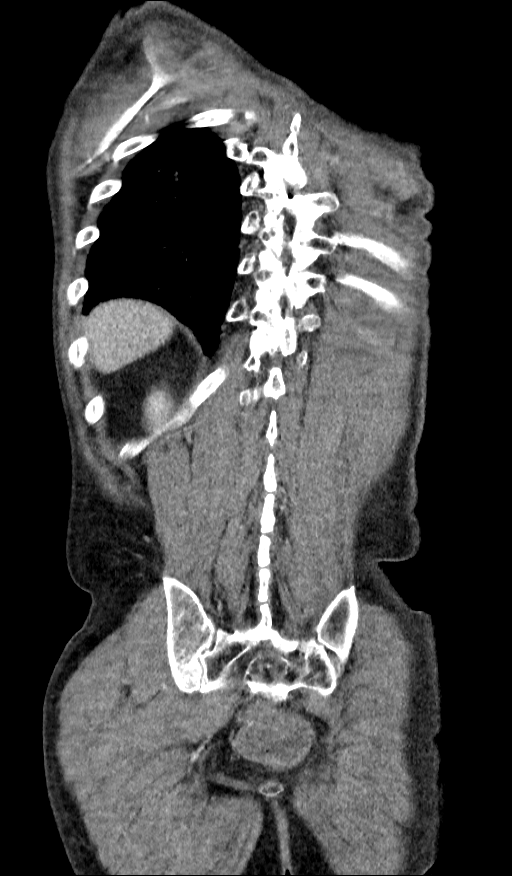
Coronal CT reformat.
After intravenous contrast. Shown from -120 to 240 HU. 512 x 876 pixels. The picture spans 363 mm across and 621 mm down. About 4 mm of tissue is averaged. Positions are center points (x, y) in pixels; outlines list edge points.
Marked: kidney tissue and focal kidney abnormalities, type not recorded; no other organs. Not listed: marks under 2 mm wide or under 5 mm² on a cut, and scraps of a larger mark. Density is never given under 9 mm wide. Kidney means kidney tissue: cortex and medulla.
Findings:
Right kidney tissue: outline (156, 390) (164, 392) (166, 396) (166, 402) (168, 408) (168, 414) (164, 420) (163, 424) (159, 428) (155, 428) (152, 425) (150, 417) (147, 412) (148, 398) (151, 395) (152, 392). No left kidney on this image.
The right kidney shows no marked lesion here.